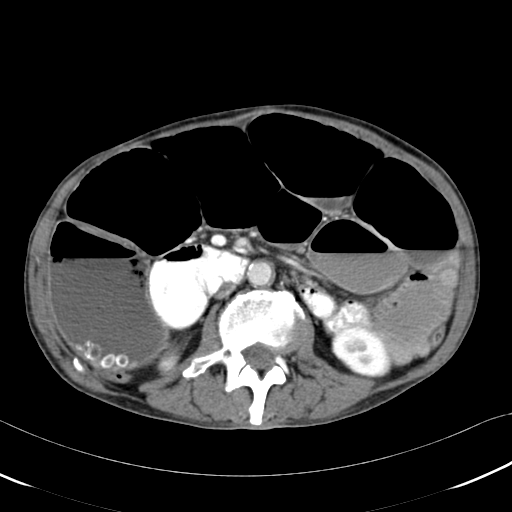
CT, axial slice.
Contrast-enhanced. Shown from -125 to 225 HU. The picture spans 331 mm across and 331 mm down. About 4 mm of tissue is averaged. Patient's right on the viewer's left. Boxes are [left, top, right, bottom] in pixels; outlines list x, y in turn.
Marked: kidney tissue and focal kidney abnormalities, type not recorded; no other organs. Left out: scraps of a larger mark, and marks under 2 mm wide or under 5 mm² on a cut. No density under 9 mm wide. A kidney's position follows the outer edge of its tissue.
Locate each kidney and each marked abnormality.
The right renal parenchyma is at [159, 354, 179, 373]. Left kidney [332, 327, 390, 377], at the level of its lower pole.
No focal abnormality is marked in either kidney on this image.